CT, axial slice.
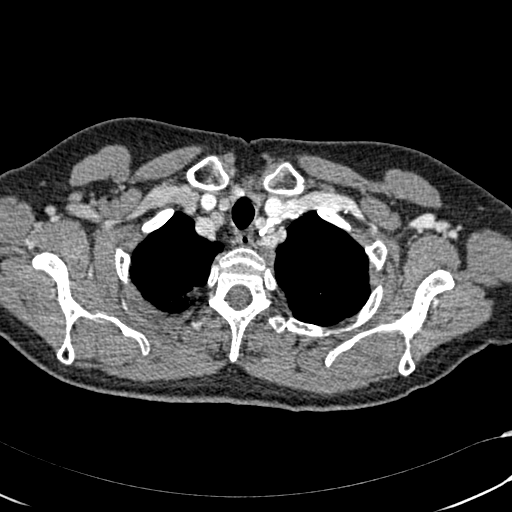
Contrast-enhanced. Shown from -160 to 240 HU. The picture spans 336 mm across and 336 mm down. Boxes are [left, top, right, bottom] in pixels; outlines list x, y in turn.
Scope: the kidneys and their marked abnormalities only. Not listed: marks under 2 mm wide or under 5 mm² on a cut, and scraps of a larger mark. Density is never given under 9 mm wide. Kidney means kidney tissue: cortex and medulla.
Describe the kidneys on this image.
No kidney is on this slice, which lies roughly 24 cm above the level of the kidneys.